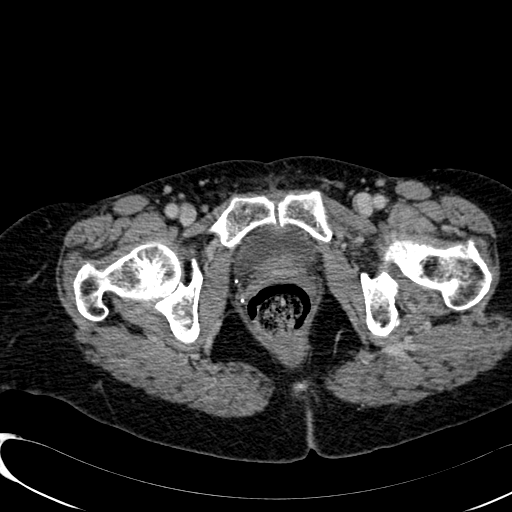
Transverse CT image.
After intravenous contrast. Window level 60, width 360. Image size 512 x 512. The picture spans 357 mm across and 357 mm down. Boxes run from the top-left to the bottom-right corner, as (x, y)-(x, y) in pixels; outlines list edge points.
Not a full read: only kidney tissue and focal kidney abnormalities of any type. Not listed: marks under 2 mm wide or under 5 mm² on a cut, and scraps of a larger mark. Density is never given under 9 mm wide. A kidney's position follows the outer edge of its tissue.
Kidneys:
No kidney is on this slice, which lies about 18 cm below the level of the kidneys.